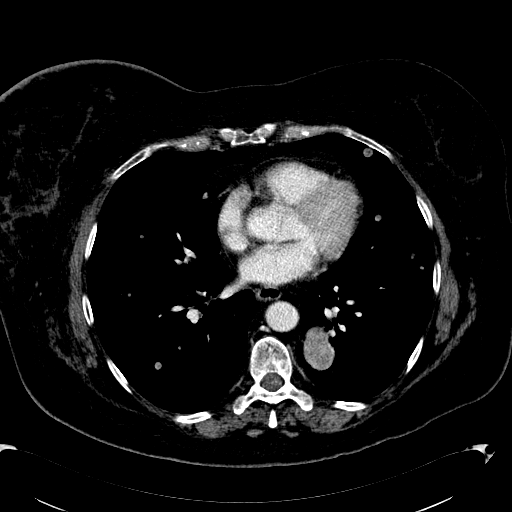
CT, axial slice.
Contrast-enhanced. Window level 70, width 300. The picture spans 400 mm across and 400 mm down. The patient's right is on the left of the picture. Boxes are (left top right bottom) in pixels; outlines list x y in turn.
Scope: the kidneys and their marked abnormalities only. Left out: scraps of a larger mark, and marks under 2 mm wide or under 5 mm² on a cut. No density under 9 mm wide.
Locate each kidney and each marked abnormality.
This slice is about 9 cm above the level of the kidneys and shows no kidney.